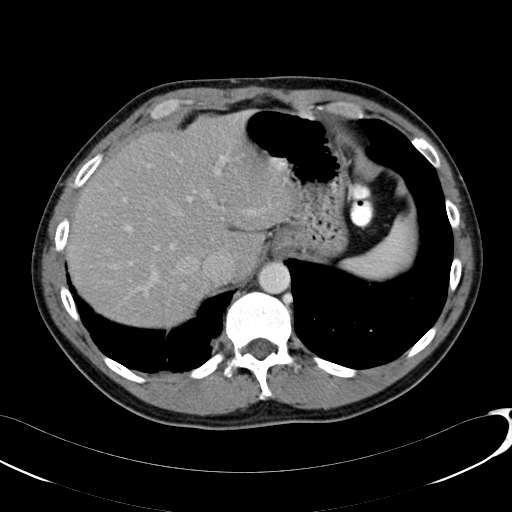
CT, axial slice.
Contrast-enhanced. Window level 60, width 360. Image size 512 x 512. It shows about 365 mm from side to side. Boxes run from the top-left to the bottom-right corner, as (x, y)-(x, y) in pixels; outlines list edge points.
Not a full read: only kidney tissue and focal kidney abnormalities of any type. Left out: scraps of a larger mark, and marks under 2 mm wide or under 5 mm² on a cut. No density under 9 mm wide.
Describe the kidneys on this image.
This slice is roughly 3 cm above the level of the kidneys and shows no kidney.